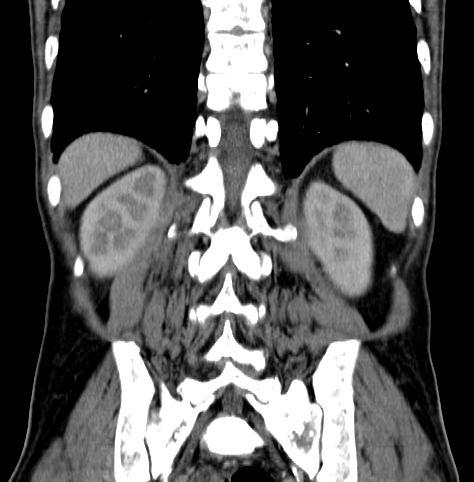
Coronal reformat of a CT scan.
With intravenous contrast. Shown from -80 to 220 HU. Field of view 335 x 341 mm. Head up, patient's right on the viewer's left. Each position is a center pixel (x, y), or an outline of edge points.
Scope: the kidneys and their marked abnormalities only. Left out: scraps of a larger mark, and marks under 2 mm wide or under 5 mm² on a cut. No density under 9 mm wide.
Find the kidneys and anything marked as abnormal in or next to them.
Right kidney tissue: outline (146, 163) (154, 163) (159, 165) (164, 173) (164, 177) (167, 183) (166, 196) (161, 207) (161, 214) (159, 220) (146, 240) (144, 246) (127, 265) (118, 270) (112, 276) (99, 276) (94, 273) (94, 271) (91, 269) (91, 265) (82, 249) (79, 224) (83, 214) (99, 193) (120, 178) (123, 178) (129, 172). Left kidney tissue: outline (315, 181) (322, 181) (337, 191) (343, 193) (355, 204) (357, 204) (366, 216) (370, 230) (370, 238) (374, 244) (375, 252) (373, 256) (373, 273) (368, 289) (364, 294) (358, 297) (346, 297) (342, 295) (333, 286) (334, 284) (328, 279) (328, 273) (324, 269) (321, 262) (314, 256) (313, 252) (309, 249) (304, 229) (304, 216) (302, 207) (305, 202) (306, 193) (310, 187) (309, 185).
No abnormality is recorded in the left kidney on this cut.